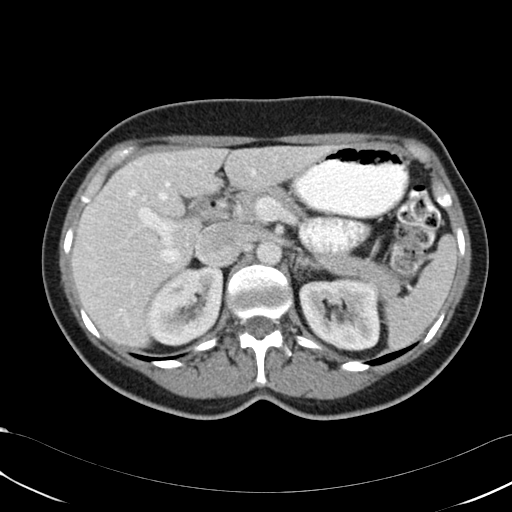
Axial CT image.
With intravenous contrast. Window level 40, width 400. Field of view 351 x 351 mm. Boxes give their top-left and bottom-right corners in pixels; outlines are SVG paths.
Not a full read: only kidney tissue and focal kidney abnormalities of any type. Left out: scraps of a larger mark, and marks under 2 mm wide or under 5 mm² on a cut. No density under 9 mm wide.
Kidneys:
Right kidney tissue: outline M201 268H217L222 273V302L220 303L219 315L217 316L216 321L206 333L199 335L194 340H191L188 343L183 344L182 346H168L167 344L160 343L156 336L153 334V332L147 327V319L149 318V311L152 307L153 300L158 295L160 290L165 286V284L173 280L179 274L187 270H200Z; the slice crosses its upper pole. Left kidney tissue: outline M340 279L363 283L373 288L376 294L377 311L380 321L379 338L375 345L362 348H361L363 350L342 349L323 341L315 334L308 324L300 302V289L305 284L313 281L326 283Z.
No focal abnormality is marked in either kidney on this image.